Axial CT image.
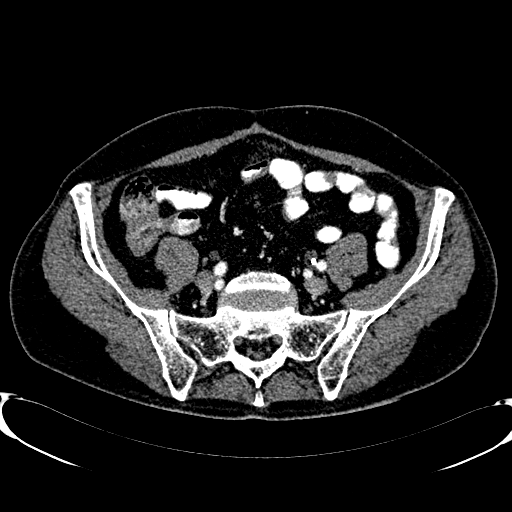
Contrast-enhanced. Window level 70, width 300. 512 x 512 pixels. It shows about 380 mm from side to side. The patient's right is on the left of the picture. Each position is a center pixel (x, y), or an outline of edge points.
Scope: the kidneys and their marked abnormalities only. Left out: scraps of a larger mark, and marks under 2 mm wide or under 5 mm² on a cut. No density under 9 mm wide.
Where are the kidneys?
No kidney is on this slice, which lies about 9 cm below the level of the kidneys.
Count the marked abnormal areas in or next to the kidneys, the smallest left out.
None.